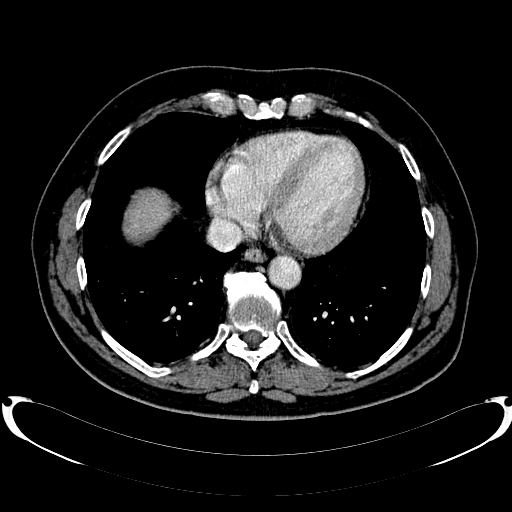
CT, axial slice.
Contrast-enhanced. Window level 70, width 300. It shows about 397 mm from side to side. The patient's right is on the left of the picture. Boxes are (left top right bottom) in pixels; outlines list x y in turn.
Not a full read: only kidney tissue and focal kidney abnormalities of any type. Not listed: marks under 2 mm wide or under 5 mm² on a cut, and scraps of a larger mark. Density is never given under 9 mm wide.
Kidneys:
No kidney is on this slice, which lies roughly 9 cm above the level of the kidneys.